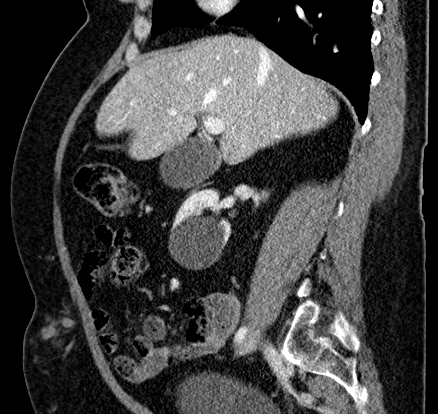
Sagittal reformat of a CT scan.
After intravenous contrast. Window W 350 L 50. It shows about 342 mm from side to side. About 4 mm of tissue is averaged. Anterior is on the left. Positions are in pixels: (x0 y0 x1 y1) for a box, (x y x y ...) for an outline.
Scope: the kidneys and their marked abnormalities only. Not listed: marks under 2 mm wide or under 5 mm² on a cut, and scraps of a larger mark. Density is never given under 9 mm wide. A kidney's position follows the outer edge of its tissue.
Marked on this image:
Right kidney tissue: in two parts, outline (208 189 215 189 218 193 219 196 218 210 214 211 210 207 203 207 196 214 195 217 182 223 171 233 171 228 177 213 188 199 195 193) and outline (217 218 225 220 230 226 230 235 223 248 221 247 224 241 224 233).
[{"finding": "focal abnormality", "kidney": "right", "size": "45 by 40 mm", "density": "attenuation near 5 HU, near water density", "location": "outline (196 216 211 216 217 219 224 231 224 242 219 254 215 261 203 270 188 269 178 262 170 251 170 239 173 231 182 222)"}]